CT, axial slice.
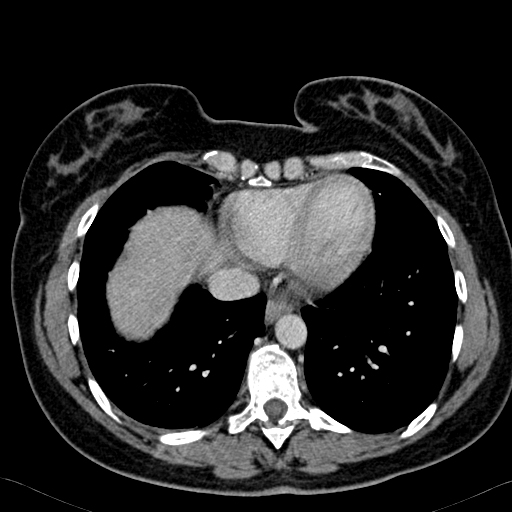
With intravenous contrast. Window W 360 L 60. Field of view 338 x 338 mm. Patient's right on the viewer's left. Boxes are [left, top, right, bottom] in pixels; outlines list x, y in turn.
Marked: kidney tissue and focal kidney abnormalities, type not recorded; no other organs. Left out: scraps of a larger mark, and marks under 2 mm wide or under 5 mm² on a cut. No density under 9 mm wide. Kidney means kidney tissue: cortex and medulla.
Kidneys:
The slice lies above the level of the kidneys, by roughly 4 cm; no kidney tissue is cut.